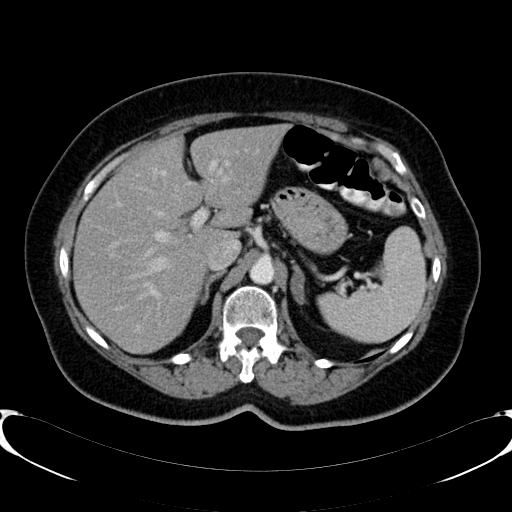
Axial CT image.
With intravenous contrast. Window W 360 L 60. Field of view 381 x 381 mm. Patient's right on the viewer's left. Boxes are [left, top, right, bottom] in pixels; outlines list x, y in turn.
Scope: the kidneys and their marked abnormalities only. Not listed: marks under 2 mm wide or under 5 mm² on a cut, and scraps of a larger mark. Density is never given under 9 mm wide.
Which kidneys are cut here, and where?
The slice lies above the level of the kidneys, by less than 3 cm; no kidney tissue is cut.
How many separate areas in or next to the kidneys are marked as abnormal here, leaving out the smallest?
None.